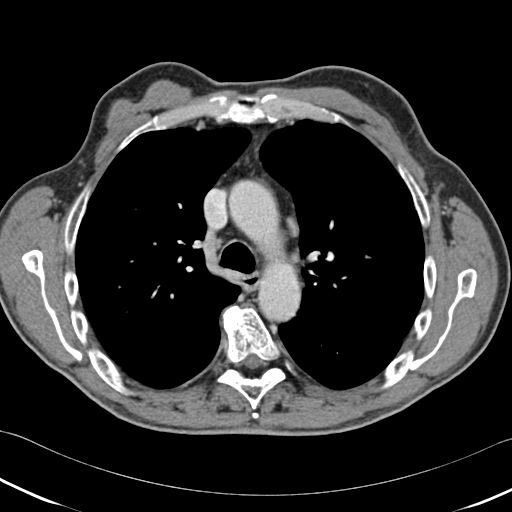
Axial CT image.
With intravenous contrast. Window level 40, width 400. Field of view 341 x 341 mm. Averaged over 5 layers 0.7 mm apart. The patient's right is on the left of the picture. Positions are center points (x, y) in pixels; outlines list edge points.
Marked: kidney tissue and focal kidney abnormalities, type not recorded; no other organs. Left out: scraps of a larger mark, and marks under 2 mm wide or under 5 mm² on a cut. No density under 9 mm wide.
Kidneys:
This slice is roughly 16 cm above the level of the kidneys and shows no kidney.